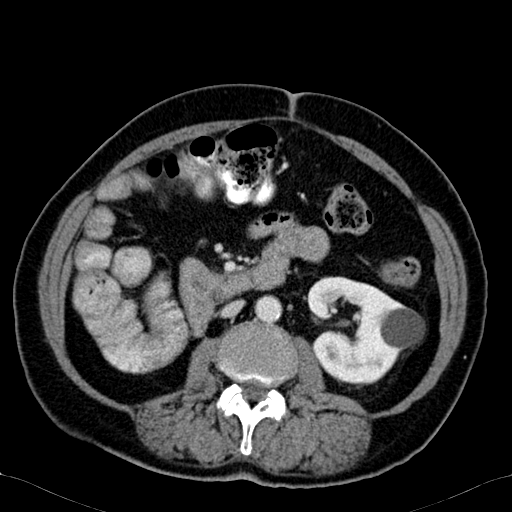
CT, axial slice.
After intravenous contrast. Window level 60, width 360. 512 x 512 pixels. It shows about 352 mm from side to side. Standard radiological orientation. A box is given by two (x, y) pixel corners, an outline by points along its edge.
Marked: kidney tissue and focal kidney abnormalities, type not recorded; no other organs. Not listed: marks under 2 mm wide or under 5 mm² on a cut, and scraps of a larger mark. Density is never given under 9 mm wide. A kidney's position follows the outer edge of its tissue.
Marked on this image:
The right kidney is absent. Left kidney tissue: outline (329, 277) (344, 277) (355, 282) (364, 283) (376, 287) (386, 293) (401, 307) (390, 311) (388, 314) (384, 316) (381, 321) (380, 329) (384, 341) (388, 345) (398, 348) (401, 351) (387, 372) (375, 382) (348, 383) (338, 380) (331, 376) (323, 368) (316, 357) (314, 352) (314, 342) (325, 330) (333, 330) (338, 334) (344, 336) (349, 341) (355, 341) (355, 344) (359, 329) (362, 324) (361, 310) (346, 299) (338, 299) (335, 301) (330, 308) (330, 316) (321, 317) (316, 316) (314, 314) (308, 304) (308, 294) (317, 283); the slice crosses its interpolar region.
| Finding and side | Description | Size on this cut | Attenuation | Position |
|---|---|---|---|---|
| abnormality, left kidney | seen only at its margin on this cut | - | - | (327, 352)-(334, 359) |
| abnormality, left kidney | lateral part | 31 x 30 mm | average density 5 HU, close to water in density | (379, 305)-(427, 351) |